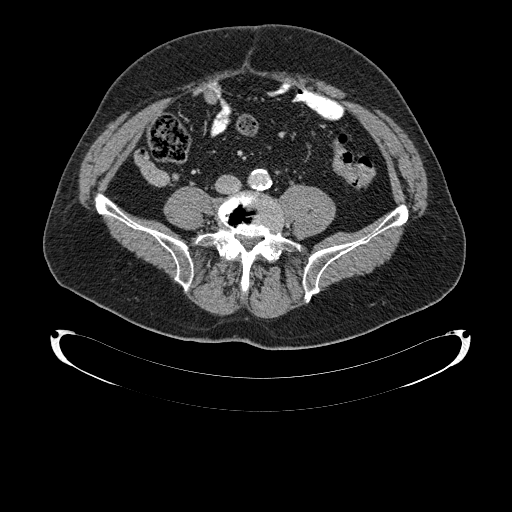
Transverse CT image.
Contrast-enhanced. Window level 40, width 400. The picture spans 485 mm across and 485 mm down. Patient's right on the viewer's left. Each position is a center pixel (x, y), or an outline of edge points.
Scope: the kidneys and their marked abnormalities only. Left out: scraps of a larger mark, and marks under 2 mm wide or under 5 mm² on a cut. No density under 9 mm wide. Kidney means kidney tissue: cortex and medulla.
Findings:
This slice is roughly 3 cm below the level of the kidneys and shows no kidney.